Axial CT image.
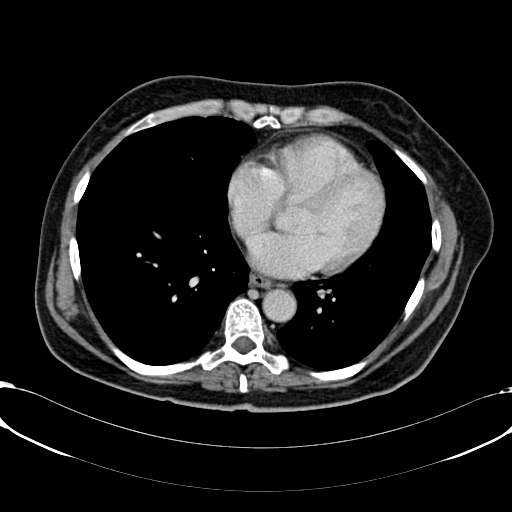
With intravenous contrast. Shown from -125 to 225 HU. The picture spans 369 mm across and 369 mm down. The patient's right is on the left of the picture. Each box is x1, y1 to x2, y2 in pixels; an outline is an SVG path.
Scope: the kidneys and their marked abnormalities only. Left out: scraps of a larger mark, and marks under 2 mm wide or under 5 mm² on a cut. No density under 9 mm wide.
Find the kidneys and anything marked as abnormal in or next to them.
The slice lies above the level of the kidneys, by about 9 cm; no kidney tissue is cut.